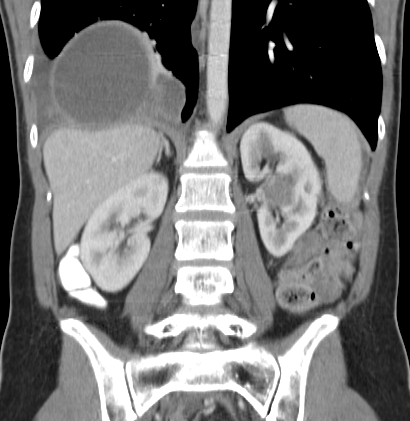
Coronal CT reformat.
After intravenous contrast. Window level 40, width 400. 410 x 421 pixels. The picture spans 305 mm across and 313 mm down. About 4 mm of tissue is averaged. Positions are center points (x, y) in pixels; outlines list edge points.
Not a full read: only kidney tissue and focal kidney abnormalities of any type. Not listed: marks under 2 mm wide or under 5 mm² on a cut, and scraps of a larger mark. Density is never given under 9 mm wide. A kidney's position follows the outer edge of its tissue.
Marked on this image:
Right kidney tissue: outline (153, 173) (161, 174) (161, 177) (166, 180) (168, 184) (164, 209) (154, 219) (148, 218) (143, 212) (132, 216) (128, 220) (123, 229) (122, 235) (125, 236) (120, 242) (116, 242) (114, 244) (114, 245) (120, 250) (123, 250) (130, 245) (128, 238) (133, 235) (142, 233) (149, 238) (150, 242) (149, 252) (146, 260) (136, 275) (126, 286) (118, 291) (107, 292) (98, 286) (93, 277) (87, 271) (81, 259) (81, 238) (85, 231) (87, 222) (95, 210) (106, 201) (106, 198) (114, 195) (123, 186) (129, 185) (141, 177). Left kidney tissue: outline (260, 121) (264, 121) (290, 135) (293, 135) (298, 139) (305, 146) (306, 150) (309, 153) (320, 178) (320, 189) (316, 200) (315, 216) (313, 222) (298, 240) (292, 245) (291, 250) (280, 258) (276, 258) (270, 254) (264, 245) (260, 234) (258, 213) (262, 200) (268, 200) (269, 204) (273, 206) (271, 209) (271, 212) (276, 217) (279, 218) (279, 224) (277, 226) (280, 227) (284, 220) (283, 209) (281, 207) (292, 204) (292, 198) (294, 196) (292, 192) (294, 190) (298, 178) (296, 175) (293, 174) (284, 174) (274, 178) (270, 182) (263, 182) (259, 180) (251, 181) (247, 179) (242, 165) (240, 143) (248, 129) (254, 123) (258, 123).
Abnormality of the left kidney, 30 mm, outline (282, 174) (294, 174) (297, 175) (298, 177) (294, 191) (292, 193) (292, 194) (294, 196) (292, 199) (293, 203) (292, 205) (288, 206) (269, 205) (268, 201) (263, 197) (265, 193) (263, 191) (266, 185) (273, 178); average density 55 HU, lower than the kidney tissue beside it (about 120 HU).
Abnormality of the left kidney, lateral part, 46 mm, outline (311, 230) (317, 230) (318, 235) (316, 238) (318, 240) (337, 240) (346, 246) (343, 246) (341, 248) (324, 248) (318, 252) (314, 252) (313, 253) (316, 256) (305, 260) (301, 265) (296, 267) (289, 266) (287, 264) (289, 262) (287, 260) (290, 254) (289, 251) (294, 244) (297, 244) (299, 242) (297, 240) (302, 239) (303, 232) (307, 232); about 50 HU inside, darker than the nearby kidney tissue (about 160 HU).
No abnormality is recorded in the right kidney on this cut.